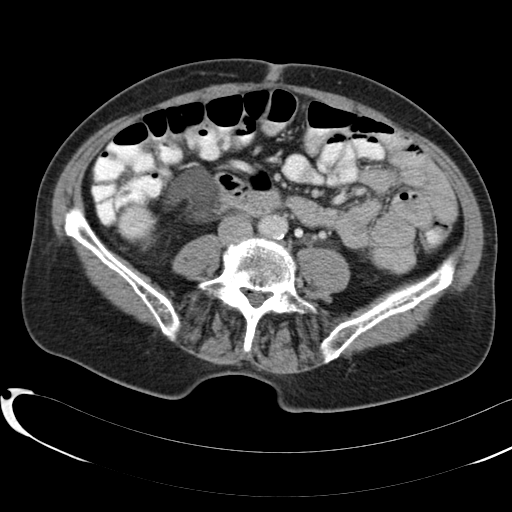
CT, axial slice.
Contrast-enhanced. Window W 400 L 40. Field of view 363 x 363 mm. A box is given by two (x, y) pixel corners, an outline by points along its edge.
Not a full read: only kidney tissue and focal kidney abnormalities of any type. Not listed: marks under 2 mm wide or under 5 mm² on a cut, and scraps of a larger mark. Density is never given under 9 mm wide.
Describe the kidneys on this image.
Right kidney (118, 206)-(156, 241). Only the very edge of the left kidney is cut.
The right kidney shows no marked focal abnormality here.